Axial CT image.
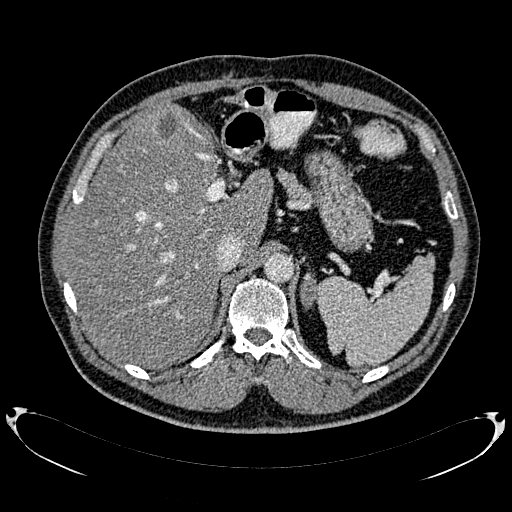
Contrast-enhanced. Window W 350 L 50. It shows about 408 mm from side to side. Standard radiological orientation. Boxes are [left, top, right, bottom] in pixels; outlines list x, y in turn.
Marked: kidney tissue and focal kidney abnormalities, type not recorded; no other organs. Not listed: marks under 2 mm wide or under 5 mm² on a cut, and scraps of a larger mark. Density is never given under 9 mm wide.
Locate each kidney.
This slice is about 3 cm above the level of the kidneys and shows no kidney.
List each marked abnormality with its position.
None.